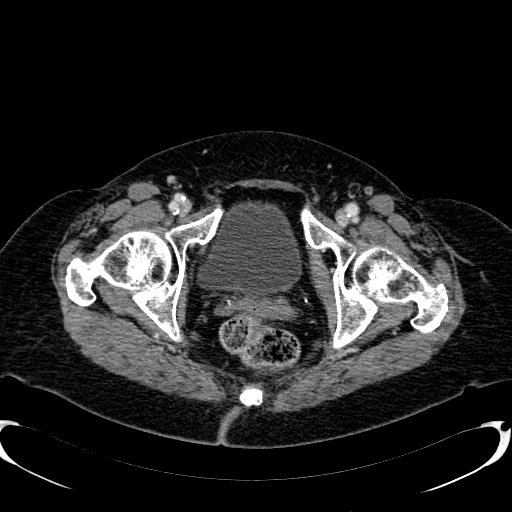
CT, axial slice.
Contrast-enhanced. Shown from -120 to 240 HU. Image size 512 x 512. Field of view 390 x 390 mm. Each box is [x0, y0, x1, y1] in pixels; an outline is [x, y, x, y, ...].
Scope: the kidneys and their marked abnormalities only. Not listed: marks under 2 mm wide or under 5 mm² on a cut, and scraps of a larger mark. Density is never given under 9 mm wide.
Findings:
No kidney is on this slice, which lies roughly 17 cm below the level of the kidney.